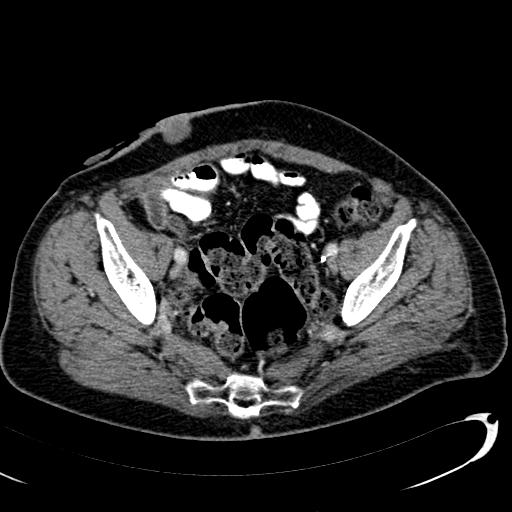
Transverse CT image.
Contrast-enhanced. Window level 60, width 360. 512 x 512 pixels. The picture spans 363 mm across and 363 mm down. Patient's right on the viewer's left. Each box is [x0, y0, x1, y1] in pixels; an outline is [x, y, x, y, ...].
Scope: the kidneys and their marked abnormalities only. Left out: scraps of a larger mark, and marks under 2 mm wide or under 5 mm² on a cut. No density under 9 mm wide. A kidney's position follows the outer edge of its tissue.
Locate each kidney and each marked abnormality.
The slice lies below the level of the kidneys, by roughly 8 cm; no kidney tissue is cut.